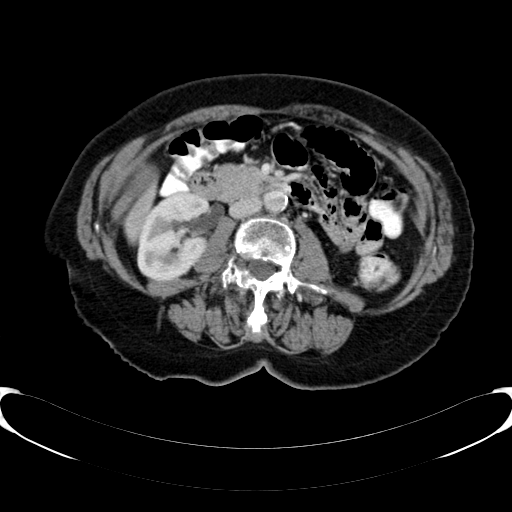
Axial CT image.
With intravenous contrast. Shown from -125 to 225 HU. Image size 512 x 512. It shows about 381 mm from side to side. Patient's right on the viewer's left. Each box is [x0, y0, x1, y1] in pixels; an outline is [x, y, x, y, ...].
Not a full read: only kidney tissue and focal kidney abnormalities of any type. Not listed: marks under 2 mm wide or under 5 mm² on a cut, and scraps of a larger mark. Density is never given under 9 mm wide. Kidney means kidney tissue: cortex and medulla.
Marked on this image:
The right renal parenchyma is at [135, 191, 210, 281], cut through its middle third. The left kidney is not seen on this cut.
The right kidney shows no marked focal abnormality here.